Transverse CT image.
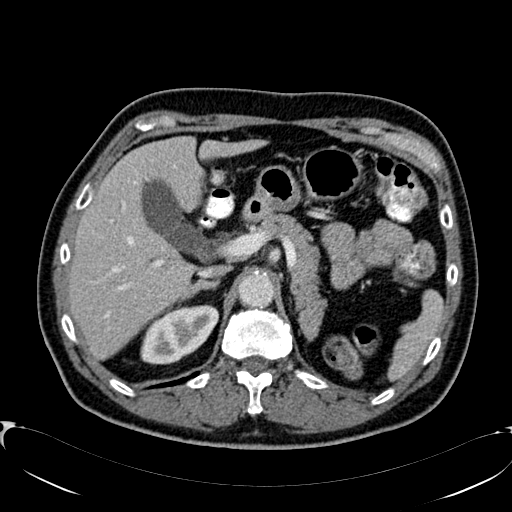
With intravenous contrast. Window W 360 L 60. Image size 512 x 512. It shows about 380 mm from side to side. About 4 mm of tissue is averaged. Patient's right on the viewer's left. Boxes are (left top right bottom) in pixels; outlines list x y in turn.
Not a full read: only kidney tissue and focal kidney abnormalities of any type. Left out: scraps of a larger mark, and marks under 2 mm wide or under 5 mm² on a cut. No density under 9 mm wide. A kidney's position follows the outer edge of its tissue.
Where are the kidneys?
The right renal parenchyma is at (139 305 221 366); the slice crosses its upper pole. No left kidney on this image.
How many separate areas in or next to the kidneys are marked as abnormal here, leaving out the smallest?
None.
No focal abnormality is marked in the right kidney on this image.